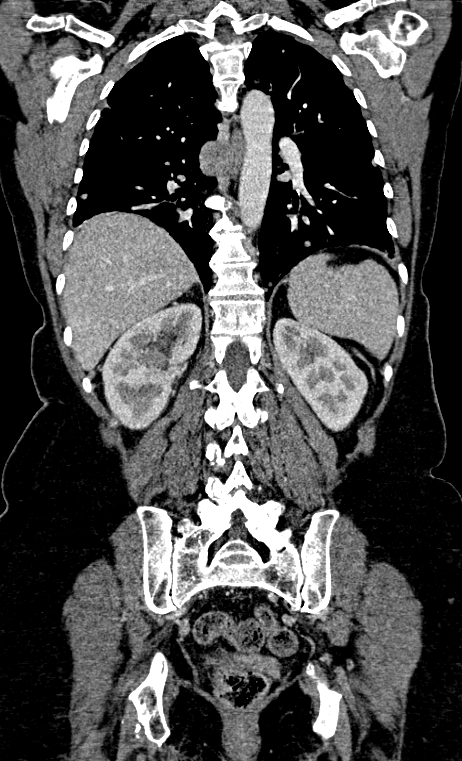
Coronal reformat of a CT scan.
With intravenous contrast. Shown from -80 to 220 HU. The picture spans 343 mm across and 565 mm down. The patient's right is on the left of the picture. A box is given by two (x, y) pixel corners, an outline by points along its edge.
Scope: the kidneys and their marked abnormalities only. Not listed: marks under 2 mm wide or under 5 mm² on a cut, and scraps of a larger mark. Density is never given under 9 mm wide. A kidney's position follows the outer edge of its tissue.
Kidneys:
Right kidney tissue: (100, 301)-(204, 432). Left kidney tissue: (271, 316)-(370, 433).
Right renal focal lesion, at (133, 344)-(145, 348); only its edge is cut here.
No focal abnormality is marked in the left kidney on this image.